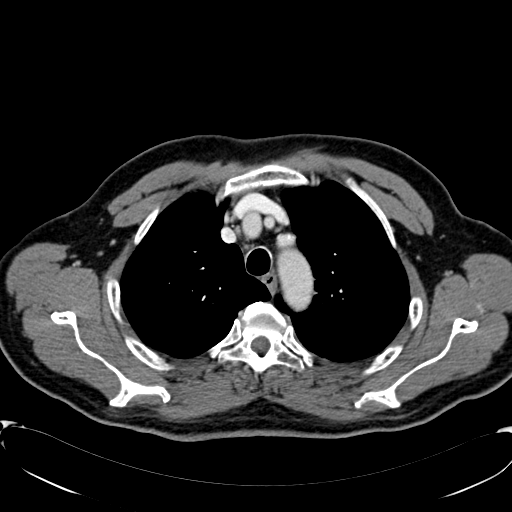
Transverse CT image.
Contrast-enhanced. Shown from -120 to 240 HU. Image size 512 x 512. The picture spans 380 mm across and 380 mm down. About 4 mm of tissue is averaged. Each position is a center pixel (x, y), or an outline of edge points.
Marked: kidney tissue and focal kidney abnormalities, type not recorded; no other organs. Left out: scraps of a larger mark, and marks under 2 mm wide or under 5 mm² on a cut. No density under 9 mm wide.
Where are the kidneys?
The slice lies above the level of the kidney, by about 21 cm; no kidney tissue is cut.
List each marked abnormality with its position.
None.